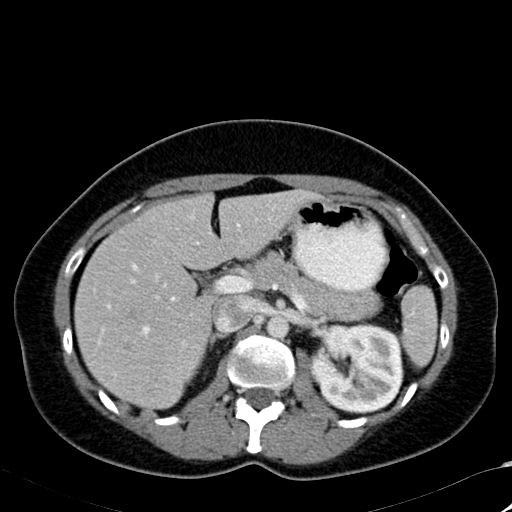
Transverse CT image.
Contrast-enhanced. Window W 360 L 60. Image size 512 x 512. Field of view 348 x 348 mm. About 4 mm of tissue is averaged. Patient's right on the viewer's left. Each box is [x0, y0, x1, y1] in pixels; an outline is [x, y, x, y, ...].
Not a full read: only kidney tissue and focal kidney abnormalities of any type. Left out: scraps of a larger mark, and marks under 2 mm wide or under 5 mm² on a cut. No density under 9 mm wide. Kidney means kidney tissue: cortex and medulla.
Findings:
This cut lies at the very end of the right kidney. Left kidney tissue: [310, 324, 404, 414].
No lesion is recorded in the left kidney on this cut.